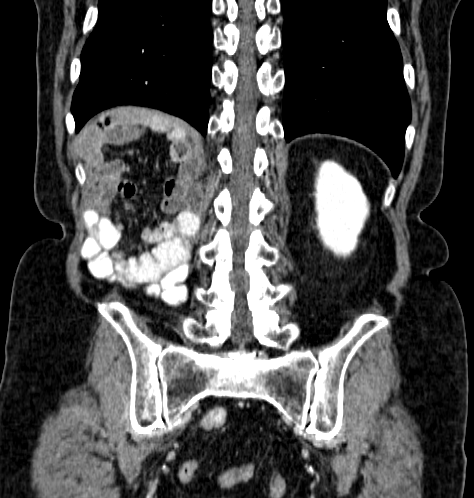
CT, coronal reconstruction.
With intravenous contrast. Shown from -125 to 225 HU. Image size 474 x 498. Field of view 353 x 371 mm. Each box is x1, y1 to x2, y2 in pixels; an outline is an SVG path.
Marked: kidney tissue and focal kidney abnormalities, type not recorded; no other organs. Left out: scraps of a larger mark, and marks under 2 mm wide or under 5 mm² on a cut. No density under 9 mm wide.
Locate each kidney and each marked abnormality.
No right kidney on this image. Left kidney x1=313 y1=159 x2=372 y2=258.
The left kidney shows no marked focal lesion here.